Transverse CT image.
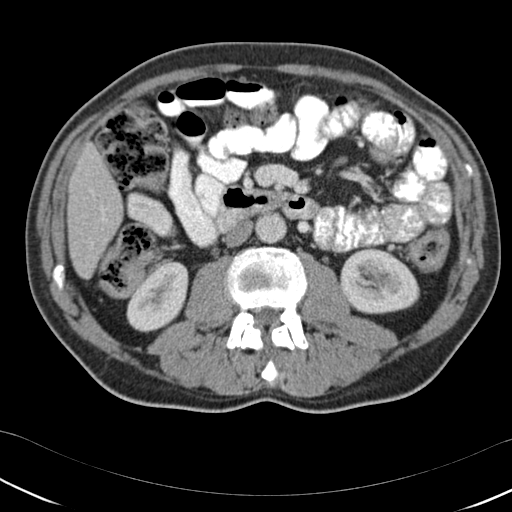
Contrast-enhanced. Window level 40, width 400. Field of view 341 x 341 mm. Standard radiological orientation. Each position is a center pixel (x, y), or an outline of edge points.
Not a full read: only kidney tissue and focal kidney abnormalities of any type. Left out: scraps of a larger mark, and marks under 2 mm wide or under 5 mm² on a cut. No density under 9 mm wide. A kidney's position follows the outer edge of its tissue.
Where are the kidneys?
Right kidney tissue: outline (167, 263) (180, 263) (185, 267) (186, 271) (188, 272) (188, 285) (186, 286) (185, 300) (183, 301) (182, 308) (177, 313) (176, 318) (174, 320) (166, 324) (165, 326) (159, 327) (158, 329) (151, 330) (150, 332) (143, 332) (142, 330) (137, 329) (129, 323) (129, 302) (131, 301) (135, 290) (156, 269); the slice crosses its lower third. Left kidney tissue: outline (362, 249) (380, 249) (381, 251) (387, 252) (388, 254) (392, 255) (397, 260) (401, 261) (408, 267) (408, 269) (413, 273) (414, 277) (416, 278) (417, 284) (419, 285) (419, 297) (413, 305) (405, 309) (400, 309) (399, 311) (363, 312) (354, 308) (348, 302) (347, 298) (345, 297) (344, 291) (342, 290) (342, 267) (344, 266) (345, 261) (354, 252) (361, 251); the slice crosses its lower third.
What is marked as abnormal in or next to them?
No focal abnormality is recorded in either kidney on this cut.